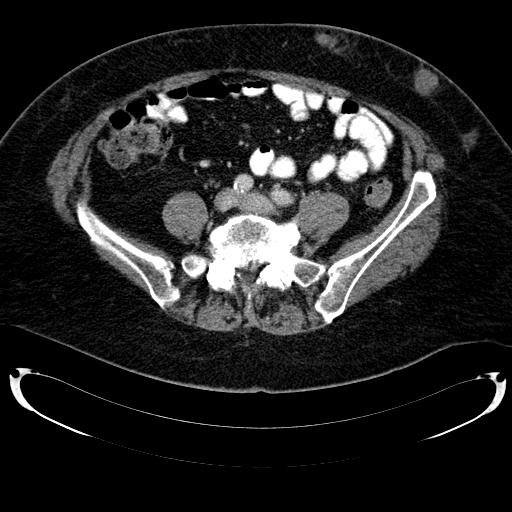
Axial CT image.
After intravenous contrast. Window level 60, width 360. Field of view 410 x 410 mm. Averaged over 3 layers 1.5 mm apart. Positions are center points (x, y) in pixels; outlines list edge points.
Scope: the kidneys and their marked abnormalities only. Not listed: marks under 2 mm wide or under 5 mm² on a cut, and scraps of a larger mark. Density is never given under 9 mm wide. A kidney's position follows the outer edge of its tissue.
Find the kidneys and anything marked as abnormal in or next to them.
The slice lies below the level of the kidney, by roughly 3 cm; no kidney tissue is cut.